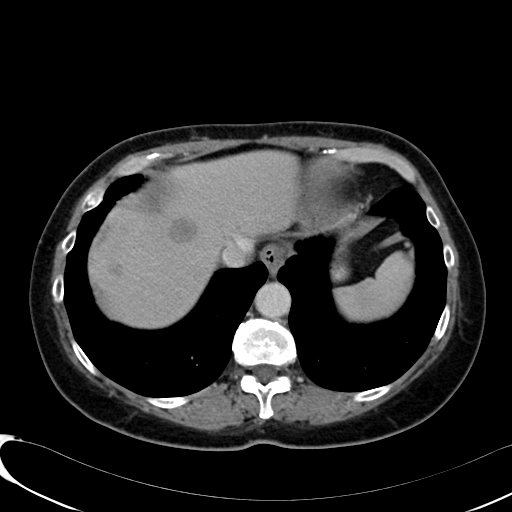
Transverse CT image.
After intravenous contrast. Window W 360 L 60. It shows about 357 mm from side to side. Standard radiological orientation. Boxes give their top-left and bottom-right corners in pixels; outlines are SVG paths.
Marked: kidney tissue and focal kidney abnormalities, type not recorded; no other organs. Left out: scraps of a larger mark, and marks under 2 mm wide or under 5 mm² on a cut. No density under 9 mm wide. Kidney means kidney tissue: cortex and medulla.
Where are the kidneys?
The slice lies above the level of the kidneys, by about 3 cm; no kidney tissue is cut.
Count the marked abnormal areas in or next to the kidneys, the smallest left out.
None.